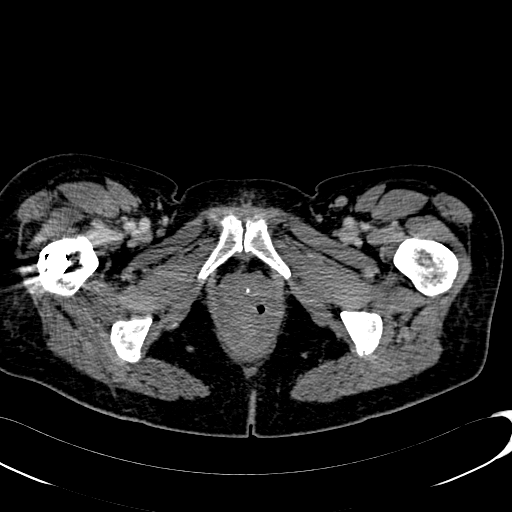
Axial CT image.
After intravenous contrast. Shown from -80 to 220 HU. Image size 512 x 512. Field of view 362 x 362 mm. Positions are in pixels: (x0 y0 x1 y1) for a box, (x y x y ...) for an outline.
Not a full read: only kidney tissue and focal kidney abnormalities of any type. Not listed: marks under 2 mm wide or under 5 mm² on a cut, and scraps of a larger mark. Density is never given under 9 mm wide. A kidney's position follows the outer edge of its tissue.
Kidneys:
No kidney is on this slice, which lies about 23 cm below the level of the kidneys.